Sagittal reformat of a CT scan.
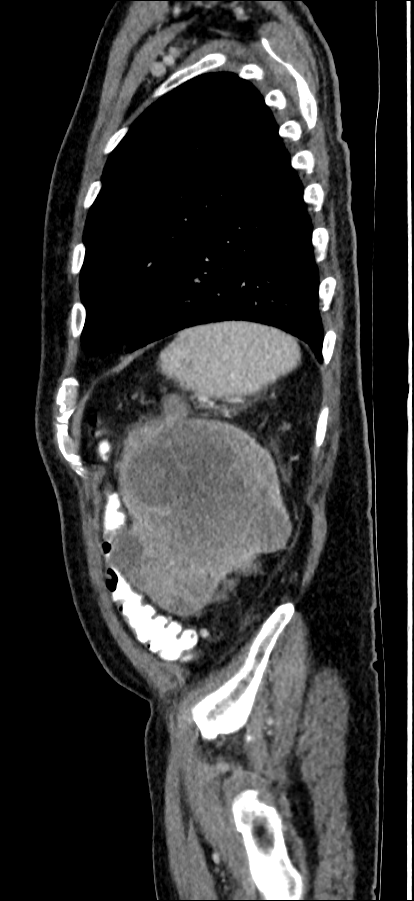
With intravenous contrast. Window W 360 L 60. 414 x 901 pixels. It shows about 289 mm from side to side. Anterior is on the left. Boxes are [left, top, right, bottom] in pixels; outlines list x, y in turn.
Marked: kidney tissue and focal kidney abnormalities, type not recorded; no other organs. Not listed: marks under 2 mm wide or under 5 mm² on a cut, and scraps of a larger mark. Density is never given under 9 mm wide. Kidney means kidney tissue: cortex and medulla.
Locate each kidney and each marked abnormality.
On the left, this cut meets only the lesion; it joins the kidney tissue on other slices.
Lesion of the left kidney, 15.1 x 12.5 cm, outline [169, 399, 179, 399, 184, 401, 187, 404, 185, 413, 188, 417, 222, 422, 228, 424, 232, 429, 238, 429, 241, 432, 244, 432, 273, 459, 276, 465, 276, 476, 281, 489, 285, 509, 289, 515, 291, 522, 290, 535, 281, 549, 259, 556, 253, 561, 259, 566, 255, 571, 245, 572, 240, 570, 233, 570, 227, 579, 220, 584, 218, 588, 218, 592, 225, 595, 226, 598, 221, 601, 207, 602, 203, 605, 203, 608, 201, 610, 202, 613, 196, 613, 191, 615, 179, 615, 167, 611, 147, 597, 145, 593, 138, 590, 134, 584, 121, 571, 122, 568, 120, 563, 113, 553, 113, 542, 117, 538, 119, 532, 123, 528, 130, 526, 132, 524, 129, 521, 130, 517, 127, 509, 123, 506, 120, 499, 121, 466, 124, 442, 130, 434, 139, 426, 158, 419, 165, 418, 166, 417, 163, 415, 164, 404]; average density 55 HU.